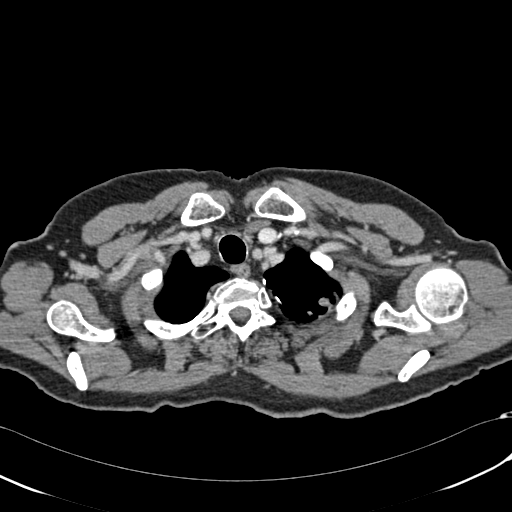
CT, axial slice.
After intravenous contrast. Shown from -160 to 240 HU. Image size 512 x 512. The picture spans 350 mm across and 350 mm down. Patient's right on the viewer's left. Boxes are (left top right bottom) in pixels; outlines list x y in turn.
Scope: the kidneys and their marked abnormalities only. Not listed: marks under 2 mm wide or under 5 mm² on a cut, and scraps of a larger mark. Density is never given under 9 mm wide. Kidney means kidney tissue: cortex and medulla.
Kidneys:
This slice is roughly 25 cm above the level of the kidneys and shows no kidney.